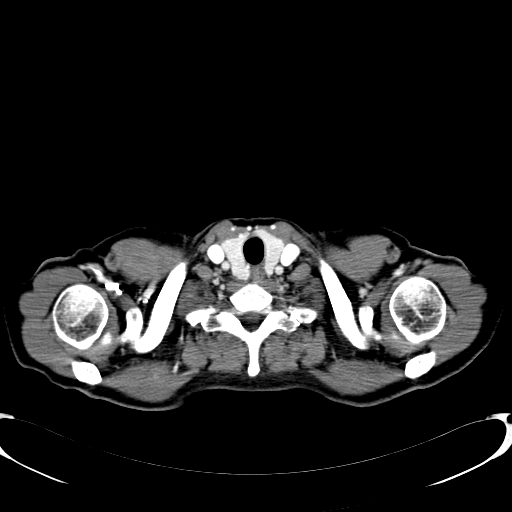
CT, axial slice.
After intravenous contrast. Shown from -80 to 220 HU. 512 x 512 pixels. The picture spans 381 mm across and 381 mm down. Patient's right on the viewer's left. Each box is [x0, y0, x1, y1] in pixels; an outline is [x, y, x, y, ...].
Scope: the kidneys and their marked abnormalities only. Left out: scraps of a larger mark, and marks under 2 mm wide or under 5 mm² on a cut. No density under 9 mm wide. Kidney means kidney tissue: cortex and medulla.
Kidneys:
This slice is roughly 28 cm above the level of the kidneys and shows no kidney.